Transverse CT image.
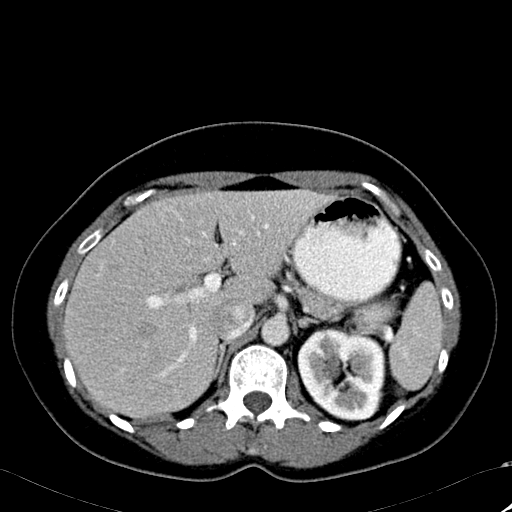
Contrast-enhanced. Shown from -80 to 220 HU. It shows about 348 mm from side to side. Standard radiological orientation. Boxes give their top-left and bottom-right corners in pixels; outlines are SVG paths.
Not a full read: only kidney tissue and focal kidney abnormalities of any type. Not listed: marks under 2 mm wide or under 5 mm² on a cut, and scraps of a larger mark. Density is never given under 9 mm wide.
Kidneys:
The right kidney is not seen on this cut. Left kidney x1=296 y1=327 x2=386 y2=422, at the level of its upper pole.
No focal abnormality is marked in the left kidney on this image.